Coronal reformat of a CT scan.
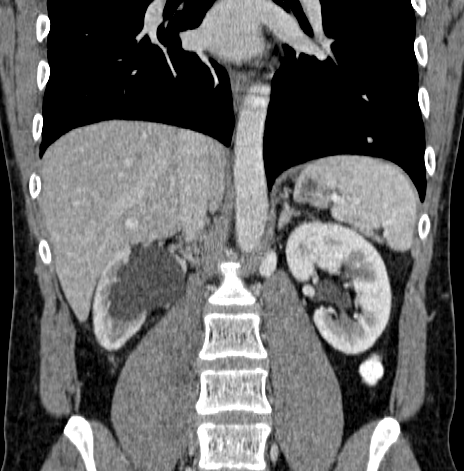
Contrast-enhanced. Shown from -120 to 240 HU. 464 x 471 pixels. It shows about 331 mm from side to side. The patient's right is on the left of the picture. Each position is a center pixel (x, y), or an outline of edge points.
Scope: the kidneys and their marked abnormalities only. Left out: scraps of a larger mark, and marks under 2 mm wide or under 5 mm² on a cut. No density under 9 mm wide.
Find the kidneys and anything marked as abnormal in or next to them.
Right kidney tissue: outline (127, 244) (130, 256) (122, 264) (111, 293) (110, 306) (112, 314) (120, 322) (129, 322) (144, 311) (147, 314) (146, 320) (140, 330) (121, 349) (114, 353) (109, 353) (100, 345) (97, 340) (96, 334) (93, 330) (93, 303) (96, 288) (103, 269) (107, 263). Left kidney tissue: outline (304, 223) (336, 223) (344, 227) (349, 227) (352, 231) (355, 231) (359, 235) (363, 236) (377, 250) (384, 261) (392, 294) (389, 321) (384, 332) (381, 334) (381, 336) (374, 345) (370, 349) (366, 350) (363, 354) (359, 354) (357, 356) (348, 356) (335, 349) (331, 345) (329, 345) (329, 343) (319, 333) (319, 330) (313, 320) (313, 314) (318, 308) (331, 309) (333, 311) (333, 316) (338, 320) (352, 321) (354, 318) (354, 314) (360, 309) (356, 303) (356, 294) (353, 291) (353, 279) (347, 275) (346, 267) (344, 265) (330, 265) (328, 263) (324, 263) (323, 259) (320, 259) (315, 263) (315, 269) (306, 282) (299, 282) (290, 270) (290, 267) (287, 262) (287, 243) (291, 233) (297, 227).
No focal abnormality is recorded in either kidney on this cut.